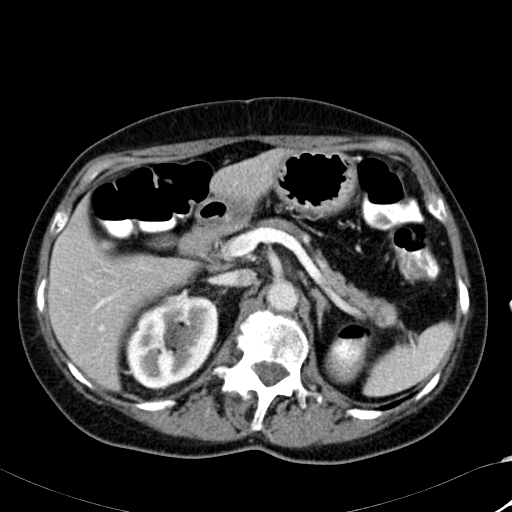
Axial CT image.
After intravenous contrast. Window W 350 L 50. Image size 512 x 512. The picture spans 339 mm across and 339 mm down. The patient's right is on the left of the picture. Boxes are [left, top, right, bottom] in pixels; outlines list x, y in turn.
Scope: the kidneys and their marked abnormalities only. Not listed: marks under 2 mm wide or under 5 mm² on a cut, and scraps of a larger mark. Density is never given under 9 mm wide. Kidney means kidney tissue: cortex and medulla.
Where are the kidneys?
Right kidney [124, 294, 219, 390], cut through its upper third. The left renal fossa holds no kidney.
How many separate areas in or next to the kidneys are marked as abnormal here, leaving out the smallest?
None.
No focal abnormality is recorded in the right kidney on this cut.